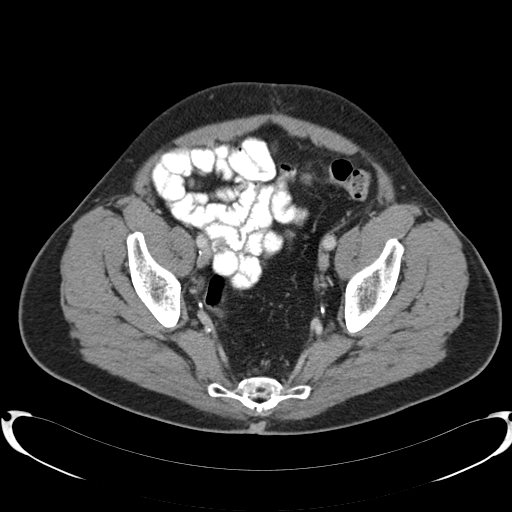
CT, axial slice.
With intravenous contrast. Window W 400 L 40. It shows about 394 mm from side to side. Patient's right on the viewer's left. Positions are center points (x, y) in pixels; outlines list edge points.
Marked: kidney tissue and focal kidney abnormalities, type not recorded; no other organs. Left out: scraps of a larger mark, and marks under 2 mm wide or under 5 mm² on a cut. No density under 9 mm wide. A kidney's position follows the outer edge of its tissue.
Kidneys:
No kidney is on this slice, which lies roughly 12 cm below the level of the kidneys.